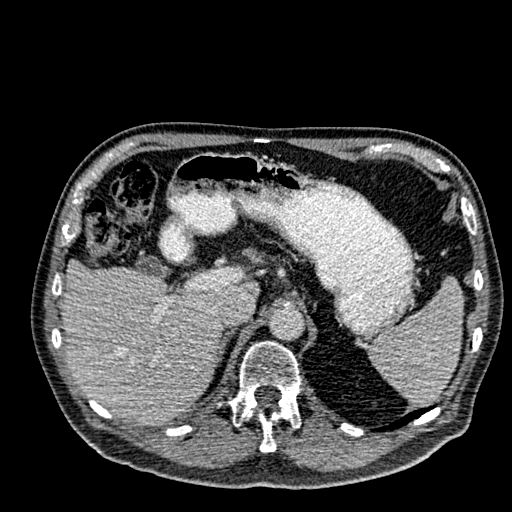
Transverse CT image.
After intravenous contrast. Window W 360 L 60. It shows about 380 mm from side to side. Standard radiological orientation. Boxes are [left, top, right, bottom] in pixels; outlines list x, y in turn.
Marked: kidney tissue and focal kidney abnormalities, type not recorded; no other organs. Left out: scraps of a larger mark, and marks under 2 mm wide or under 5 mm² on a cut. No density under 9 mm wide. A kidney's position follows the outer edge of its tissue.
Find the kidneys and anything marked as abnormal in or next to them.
No kidney is on this slice, which lies less than 3 cm above the level of the kidney.